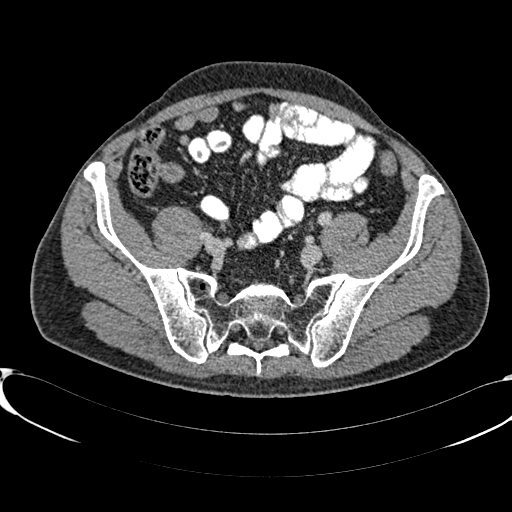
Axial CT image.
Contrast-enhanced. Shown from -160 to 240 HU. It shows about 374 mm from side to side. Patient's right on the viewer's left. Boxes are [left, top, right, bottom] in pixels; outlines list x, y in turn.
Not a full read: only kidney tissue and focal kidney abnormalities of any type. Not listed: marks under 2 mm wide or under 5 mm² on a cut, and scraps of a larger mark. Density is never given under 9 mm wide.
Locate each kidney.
The slice lies below the level of the kidneys, by about 10 cm; no kidney tissue is cut.
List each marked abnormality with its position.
None.